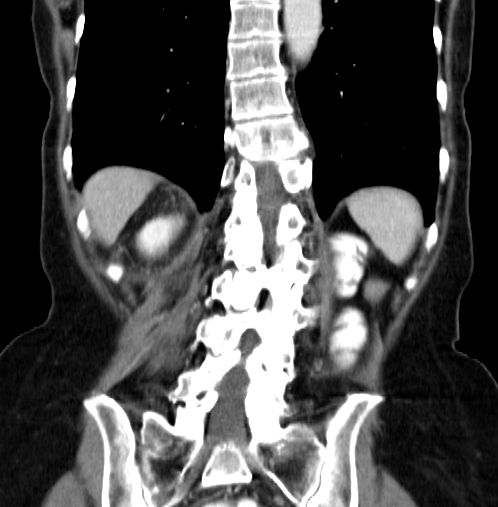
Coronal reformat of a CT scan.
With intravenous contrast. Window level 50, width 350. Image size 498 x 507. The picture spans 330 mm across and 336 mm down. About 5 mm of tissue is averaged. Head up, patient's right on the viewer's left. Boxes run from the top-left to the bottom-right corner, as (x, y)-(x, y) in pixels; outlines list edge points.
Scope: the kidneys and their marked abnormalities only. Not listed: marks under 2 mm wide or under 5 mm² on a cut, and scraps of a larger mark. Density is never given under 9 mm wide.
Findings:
The right renal parenchyma is at (136, 215)-(179, 256). The left kidney is not seen on this cut.
The right kidney shows no marked focal abnormality here.